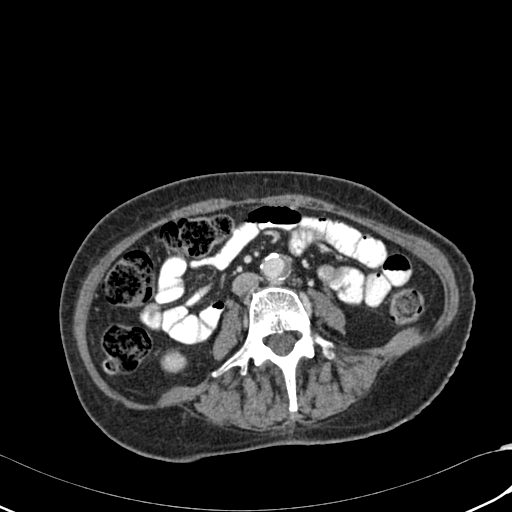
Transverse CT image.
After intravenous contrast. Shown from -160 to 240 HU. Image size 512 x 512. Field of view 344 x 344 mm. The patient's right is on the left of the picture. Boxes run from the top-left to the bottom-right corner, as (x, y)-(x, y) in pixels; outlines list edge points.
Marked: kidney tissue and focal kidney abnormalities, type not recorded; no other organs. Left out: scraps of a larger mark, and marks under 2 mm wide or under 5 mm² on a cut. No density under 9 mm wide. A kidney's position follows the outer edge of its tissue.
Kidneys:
Right kidney (160, 351)-(188, 375); the slice crosses its lower third. The left kidney is not seen on this cut.